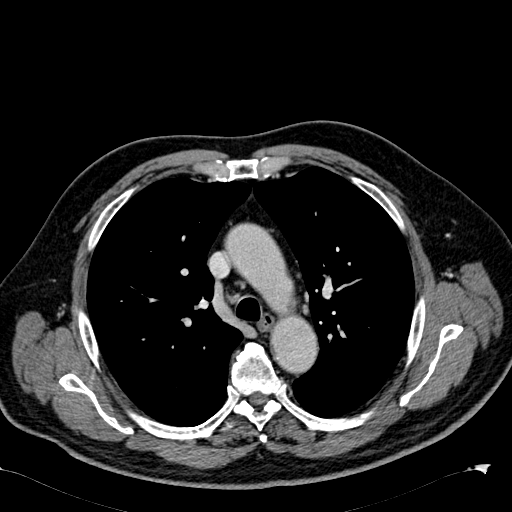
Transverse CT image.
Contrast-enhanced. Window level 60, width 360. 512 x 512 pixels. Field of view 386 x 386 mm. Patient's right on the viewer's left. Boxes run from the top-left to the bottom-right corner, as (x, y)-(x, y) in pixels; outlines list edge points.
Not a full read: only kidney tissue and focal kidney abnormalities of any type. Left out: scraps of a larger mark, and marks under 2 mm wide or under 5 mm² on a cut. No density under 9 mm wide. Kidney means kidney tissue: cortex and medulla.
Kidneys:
No kidney is on this slice, which lies roughly 22 cm above the level of the kidney.